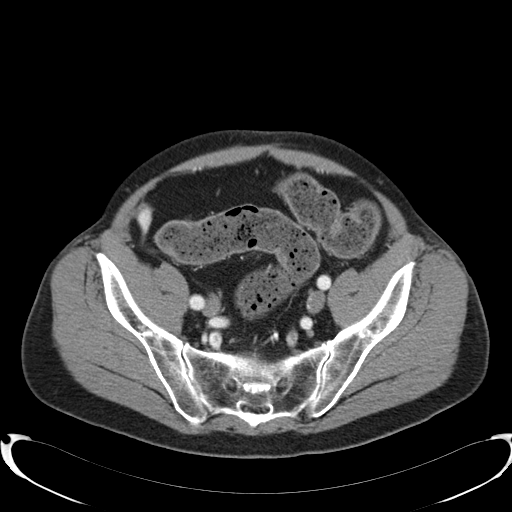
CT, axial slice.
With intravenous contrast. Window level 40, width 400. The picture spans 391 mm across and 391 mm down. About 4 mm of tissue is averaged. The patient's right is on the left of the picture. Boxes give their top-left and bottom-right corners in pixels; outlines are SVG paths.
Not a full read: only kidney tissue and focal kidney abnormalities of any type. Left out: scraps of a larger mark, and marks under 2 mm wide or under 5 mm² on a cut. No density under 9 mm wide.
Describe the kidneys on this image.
The slice lies below the level of the kidney, by about 9 cm; no kidney tissue is cut.